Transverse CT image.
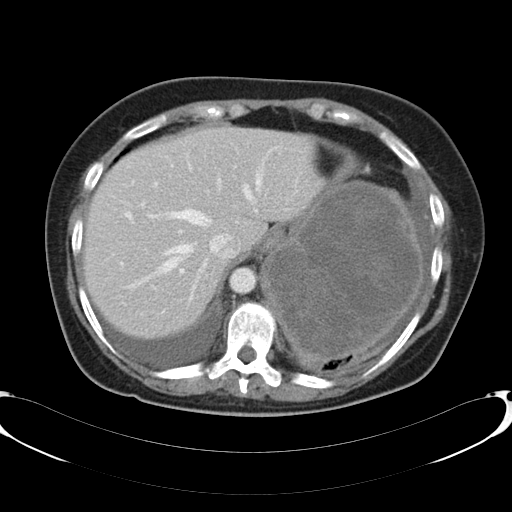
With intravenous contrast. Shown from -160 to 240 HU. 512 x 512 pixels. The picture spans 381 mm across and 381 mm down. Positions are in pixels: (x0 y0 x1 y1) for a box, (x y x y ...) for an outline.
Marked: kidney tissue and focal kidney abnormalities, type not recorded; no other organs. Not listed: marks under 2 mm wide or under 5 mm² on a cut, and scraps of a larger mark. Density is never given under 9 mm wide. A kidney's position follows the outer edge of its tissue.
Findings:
This slice is less than 3 cm above the level of the kidneys and shows no kidney.